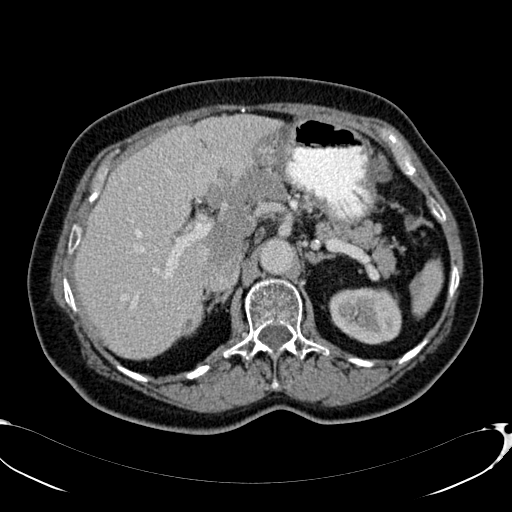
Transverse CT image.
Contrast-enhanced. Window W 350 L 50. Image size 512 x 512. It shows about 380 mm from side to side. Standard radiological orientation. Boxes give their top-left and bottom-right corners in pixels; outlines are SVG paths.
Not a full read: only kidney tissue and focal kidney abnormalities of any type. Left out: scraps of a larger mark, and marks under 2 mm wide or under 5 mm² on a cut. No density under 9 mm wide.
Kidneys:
The right kidney is not seen on this cut. Left kidney tissue: outline M361 289L386 290L390 292L391 299L397 304L401 313L400 332L394 339L384 341L377 345H370L367 343L360 342V340L354 339L342 331L331 320L330 303L335 295L342 290Z; the slice crosses its upper pole.
No focal lesion is recorded in the left kidney on this cut.